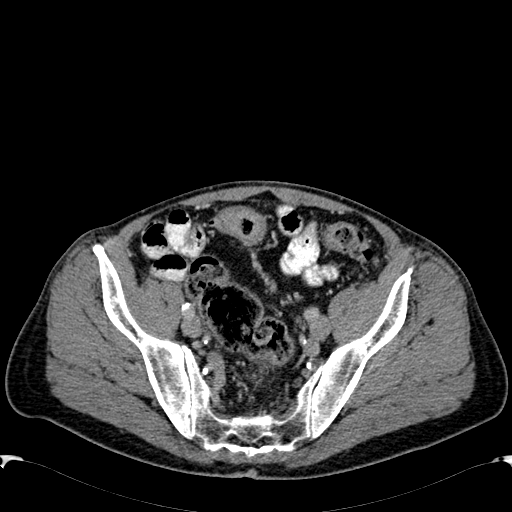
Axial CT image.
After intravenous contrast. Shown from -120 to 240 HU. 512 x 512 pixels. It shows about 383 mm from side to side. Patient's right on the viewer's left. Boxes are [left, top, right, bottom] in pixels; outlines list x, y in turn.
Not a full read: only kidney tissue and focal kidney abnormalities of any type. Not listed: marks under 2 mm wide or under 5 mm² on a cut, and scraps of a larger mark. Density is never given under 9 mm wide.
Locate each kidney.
The slice lies below the level of the kidneys, by about 11 cm; no kidney tissue is cut.
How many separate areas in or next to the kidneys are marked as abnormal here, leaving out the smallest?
None.